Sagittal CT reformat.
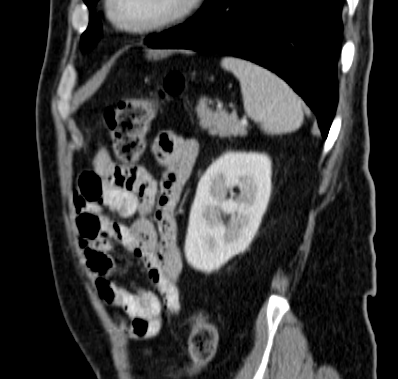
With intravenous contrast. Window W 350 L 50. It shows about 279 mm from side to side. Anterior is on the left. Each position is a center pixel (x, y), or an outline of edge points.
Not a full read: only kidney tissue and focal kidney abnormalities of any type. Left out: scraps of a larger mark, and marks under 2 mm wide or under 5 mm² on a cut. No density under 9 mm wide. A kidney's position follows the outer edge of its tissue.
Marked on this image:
Left kidney tissue: outline (225, 153) (262, 153) (269, 157) (272, 171) (270, 200) (266, 212) (261, 220) (259, 229) (251, 242) (249, 248) (245, 252) (227, 261) (220, 269) (212, 273) (204, 273) (200, 270) (195, 269) (188, 262) (185, 253) (185, 240) (188, 229) (190, 211) (192, 209) (193, 200) (196, 195) (199, 181) (203, 174) (216, 159).
The left kidney shows no marked focal abnormality here.